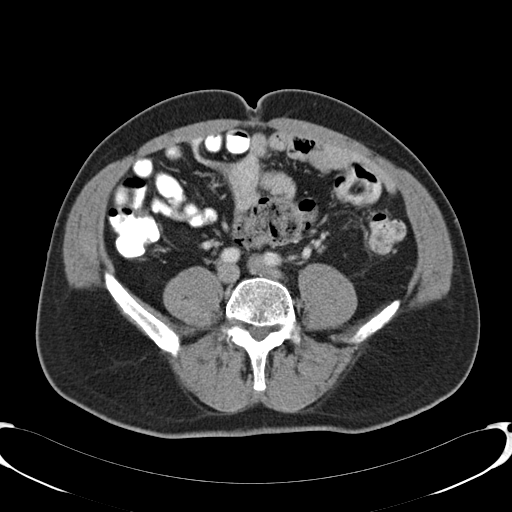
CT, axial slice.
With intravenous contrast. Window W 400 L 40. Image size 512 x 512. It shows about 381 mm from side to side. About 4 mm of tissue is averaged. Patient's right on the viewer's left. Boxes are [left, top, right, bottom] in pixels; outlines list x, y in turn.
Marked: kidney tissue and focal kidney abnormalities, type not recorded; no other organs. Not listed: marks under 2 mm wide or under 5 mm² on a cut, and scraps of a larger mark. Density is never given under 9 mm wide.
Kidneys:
The slice lies below the level of the kidneys, by roughly 5 cm; no kidney tissue is cut.